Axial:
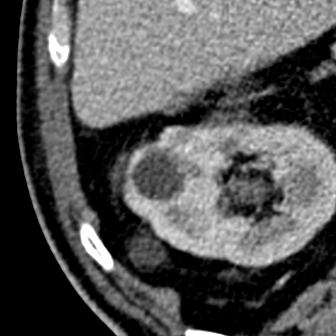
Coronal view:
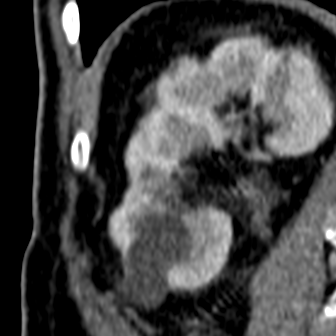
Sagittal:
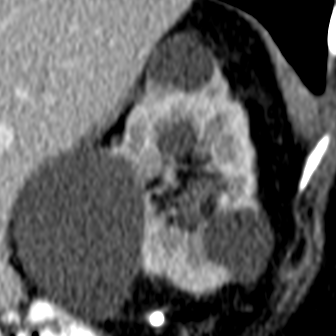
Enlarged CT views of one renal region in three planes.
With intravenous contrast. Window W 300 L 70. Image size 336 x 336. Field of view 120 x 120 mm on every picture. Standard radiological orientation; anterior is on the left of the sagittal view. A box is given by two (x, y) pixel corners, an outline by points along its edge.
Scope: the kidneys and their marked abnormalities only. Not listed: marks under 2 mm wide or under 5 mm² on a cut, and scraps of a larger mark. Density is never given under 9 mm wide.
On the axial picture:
Right kidney tissue: outline (254, 120) (265, 127) (278, 127) (280, 125) (292, 125) (294, 127) (298, 127) (308, 134) (312, 134) (320, 139) (331, 148) (335, 156) (335, 201) (333, 206) (333, 211) (328, 221) (316, 231) (313, 231) (306, 243) (299, 250) (293, 251) (279, 260) (264, 263) (262, 265) (240, 265) (237, 260) (232, 258) (201, 258) (197, 255) (193, 255) (182, 246) (171, 246) (166, 243) (157, 233) (147, 226) (142, 216) (125, 201) (123, 197) (125, 164) (132, 154) (141, 146) (150, 144) (162, 134) (179, 127) (191, 127) (193, 125) (222, 127) (224, 125) (235, 125) (240, 122) (252, 122).
- 1.7 x 1.4 cm abnormality of the right kidney, posterolateral part, outline (137, 229) (151, 229) (154, 234) (154, 237) (168, 253) (168, 262) (165, 265) (161, 265) (155, 270) (147, 272) (137, 267) (132, 262) (132, 259) (125, 247) (125, 239) (131, 238); about 10 HU inside, close to water in density.
- The right kidney has an abnormality of 2.0 x 1.7 cm, lateral part, outline (150, 151) (163, 151) (185, 171) (183, 192) (178, 197) (171, 200) (151, 200) (137, 192) (137, 187) (132, 177) (132, 167); mean about 10 HU, near water density, darker than the nearby kidney tissue (about 120 HU).
- The right kidney has an abnormality of 0.9 x 0.8 cm, lateral part, outline (174, 204) (180, 205) (183, 208) (183, 210) (187, 214) (190, 215) (190, 221) (185, 226) (172, 226) (171, 223) (166, 218) (166, 210) (171, 205).
- The right kidney has an abnormality of 2.0 x 1.5 cm, anterior part, outline (232, 86) (243, 86) (248, 91) (248, 95) (251, 99) (253, 122) (241, 122) (236, 125) (225, 125) (223, 127) (206, 127) (202, 122) (203, 117) (208, 115) (214, 109) (222, 91); about 10 HU inside, lower than the kidney tissue beside it (about 110 HU).
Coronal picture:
Right kidney tissue: outline (225, 25) (252, 26) (279, 47) (301, 48) (312, 51) (326, 68) (327, 79) (334, 102) (334, 117) (327, 135) (315, 151) (305, 152) (297, 156) (261, 156) (257, 153) (266, 152) (269, 149) (273, 132) (273, 129) (264, 115) (262, 108) (252, 104) (244, 94) (238, 91) (230, 94) (217, 106) (214, 111) (218, 118) (232, 127) (237, 128) (231, 131) (217, 148) (196, 156) (185, 157) (176, 172) (175, 184) (167, 186) (165, 189) (175, 203) (180, 207) (188, 203) (201, 203) (213, 207) (228, 216) (231, 228) (229, 252) (223, 269) (207, 282) (191, 290) (170, 292) (167, 287) (169, 271) (183, 262) (197, 239) (184, 227) (177, 215) (167, 210) (150, 210) (137, 220) (134, 240) (128, 251) (125, 254) (120, 254) (115, 248) (111, 237) (110, 216) (117, 206) (127, 185) (129, 176) (127, 148) (142, 122) (144, 111) (149, 109) (158, 100) (161, 70) (169, 62) (184, 55) (191, 56) (208, 51) (220, 39) (220, 27).
- 3.6 x 2.5 cm abnormality of the right kidney, lateral part, outline (148, 210) (168, 210) (173, 212) (180, 218) (184, 226) (197, 238) (183, 263) (169, 272) (167, 284) (168, 291) (163, 304) (158, 308) (138, 308) (127, 303) (116, 291) (114, 284) (122, 272) (118, 265) (118, 259) (128, 250) (134, 239) (136, 220).
- Abnormality of the right kidney, outline (151, 81) (156, 82) (158, 85) (158, 101) (151, 108) (145, 108) (140, 101) (140, 95) (145, 86); seen only at its margin on this cut.
- Abnormality of the right kidney, at (139, 168)-(157, 180); seen only at its margin on this cut.
- Right renal abnormality, lateral part, at (164, 116)-(191, 129).
- 0.6 x 0.3 cm abnormality of the right kidney, medial part, at (276, 54)-(293, 74).
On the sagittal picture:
Right kidney tissue: outline (216, 59) (224, 68) (230, 79) (231, 94) (234, 97) (239, 98) (243, 103) (246, 125) (255, 148) (255, 192) (263, 209) (256, 211) (249, 207) (245, 207) (239, 211) (222, 211) (216, 215) (213, 214) (217, 200) (224, 188) (219, 184) (219, 175) (212, 167) (209, 159) (203, 156) (191, 155) (191, 152) (195, 151) (201, 145) (198, 139) (199, 132) (194, 121) (196, 112) (182, 110) (173, 111) (171, 113) (171, 120) (156, 134) (155, 136) (164, 147) (183, 154) (179, 159) (176, 175) (170, 181) (159, 184) (153, 180) (148, 184) (150, 200) (169, 212) (168, 221) (171, 227) (180, 228) (185, 232) (194, 232) (198, 227) (199, 221) (204, 220) (205, 225) (199, 238) (206, 251) (207, 259) (212, 265) (223, 266) (232, 280) (225, 287) (211, 295) (189, 295) (168, 283) (159, 283) (149, 277) (135, 279) (135, 269) (139, 250) (145, 237) (147, 209) (134, 179) (129, 172) (130, 162) (124, 157) (111, 155) (108, 151) (108, 145) (115, 141) (126, 130) (135, 102) (142, 99) (138, 94) (145, 73) (148, 73) (150, 82) (157, 88) (178, 89) (185, 93) (192, 93) (210, 82) (213, 71) (212, 61).
- 6.3 x 4.8 cm abnormality of the right kidney, anterior part, outline (89, 143) (103, 145) (107, 147) (112, 155) (125, 157) (131, 162) (129, 170) (147, 208) (147, 219) (145, 239) (139, 252) (133, 285) (122, 304) (119, 314) (117, 316) (108, 316) (98, 320) (80, 321) (75, 320) (51, 303) (37, 285) (28, 267) (19, 255) (13, 239) (12, 207) (39, 161) (51, 160) (73, 148) (78, 148).
- 2.5 x 2.3 cm abnormality of the right kidney, outline (186, 30) (197, 30) (204, 43) (213, 54) (212, 66) (214, 69) (210, 83) (194, 93) (183, 93) (176, 89) (155, 88) (150, 83) (147, 72) (148, 63) (153, 57) (154, 48) (159, 43) (173, 35).
- Abnormality of the right kidney, 1.8 x 1.6 cm, outline (173, 110) (197, 111) (195, 115) (195, 121) (199, 130) (198, 138) (201, 147) (196, 151) (190, 153) (174, 152) (163, 147) (155, 138) (156, 133) (161, 127) (170, 120) (171, 111).
- Abnormality of the right kidney, posterior part, 2.8 x 2.6 cm, outline (243, 207) (251, 207) (257, 211) (263, 211) (266, 214) (274, 233) (272, 251) (266, 272) (250, 286) (234, 281) (223, 267) (209, 264) (205, 250) (199, 239) (205, 222) (208, 219) (220, 211) (238, 211).
- Right renal abnormality, posterior part, at (203, 116)-(228, 129).
The abnormality at (164, 202)-(192, 228) (axial), (164, 116)-(191, 129) (coronal) and (203, 116)-(228, 129) (sagittal) is one and the same: right kidney, axial size 0.9 x 0.8 cm.